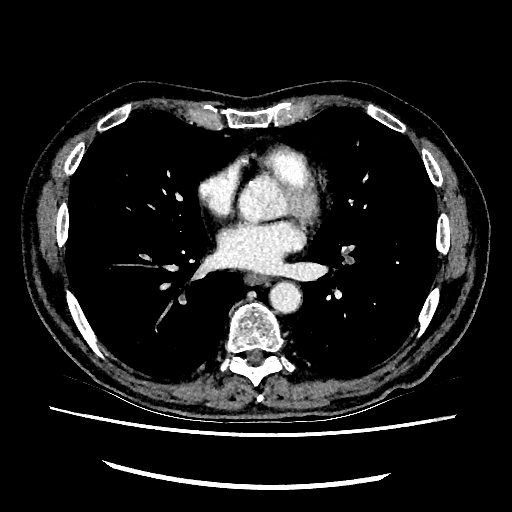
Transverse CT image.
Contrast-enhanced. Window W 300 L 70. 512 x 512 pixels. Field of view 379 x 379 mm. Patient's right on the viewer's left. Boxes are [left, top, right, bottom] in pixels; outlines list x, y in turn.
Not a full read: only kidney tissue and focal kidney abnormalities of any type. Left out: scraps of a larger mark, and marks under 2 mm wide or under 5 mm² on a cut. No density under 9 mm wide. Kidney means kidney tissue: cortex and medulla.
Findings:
No kidney is on this slice, which lies roughly 12 cm above the level of the kidneys.